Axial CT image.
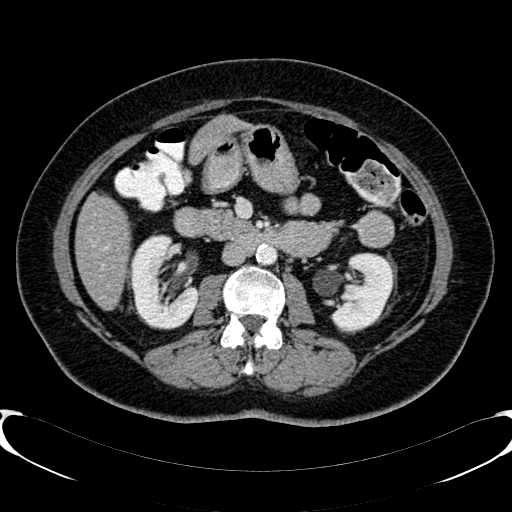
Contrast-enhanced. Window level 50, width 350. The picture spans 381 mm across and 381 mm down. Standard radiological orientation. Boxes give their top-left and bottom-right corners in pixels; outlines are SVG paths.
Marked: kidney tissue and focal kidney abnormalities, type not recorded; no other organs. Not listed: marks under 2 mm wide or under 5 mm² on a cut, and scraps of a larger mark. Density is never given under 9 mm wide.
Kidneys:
Right kidney tissue: x1=131 y1=235 x2=200 y2=331. Left kidney tissue: x1=330 y1=251 x2=394 y2=337; the slice crosses its mid portion.
- Left renal lesion, at x1=337 y1=327 x2=344 y2=334; seen only at its margin on this cut.
No lesion is recorded in the right kidney on this cut.